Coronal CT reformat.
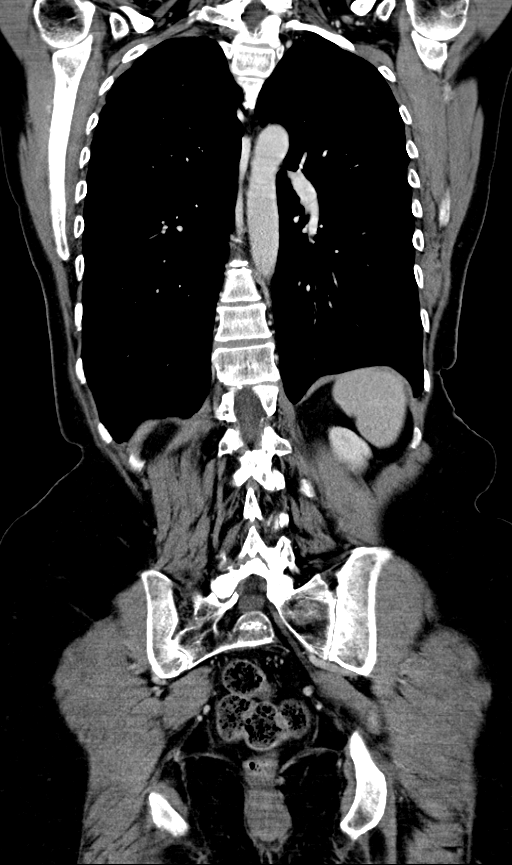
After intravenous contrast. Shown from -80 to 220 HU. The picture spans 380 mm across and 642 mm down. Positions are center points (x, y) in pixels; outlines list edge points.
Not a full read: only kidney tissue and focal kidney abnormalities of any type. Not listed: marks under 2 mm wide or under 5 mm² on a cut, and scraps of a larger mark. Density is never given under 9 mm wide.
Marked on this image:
No right kidney on this image. Left kidney tissue: outline (332, 427) (348, 428) (363, 439) (369, 446) (372, 456) (365, 470) (360, 474) (351, 472) (335, 455) (329, 440) (329, 431).
No focal abnormality is marked in the left kidney on this image.